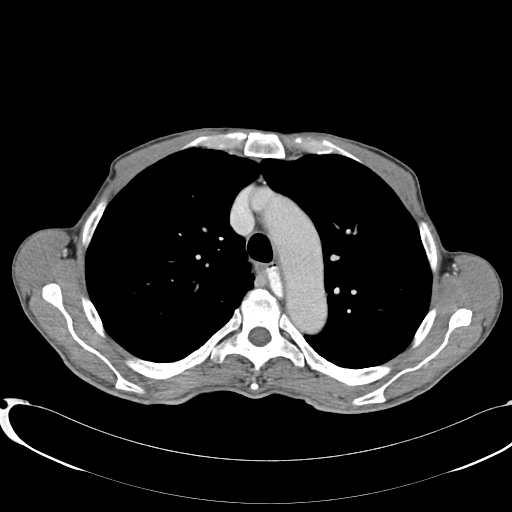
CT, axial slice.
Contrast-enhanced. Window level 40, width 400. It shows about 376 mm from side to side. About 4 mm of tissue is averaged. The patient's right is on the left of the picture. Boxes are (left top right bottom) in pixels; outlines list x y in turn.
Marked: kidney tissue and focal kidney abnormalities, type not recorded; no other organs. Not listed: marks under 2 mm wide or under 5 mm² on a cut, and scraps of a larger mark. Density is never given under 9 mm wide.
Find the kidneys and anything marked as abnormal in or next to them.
No kidney is on this slice, which lies roughly 18 cm above the level of the kidneys.